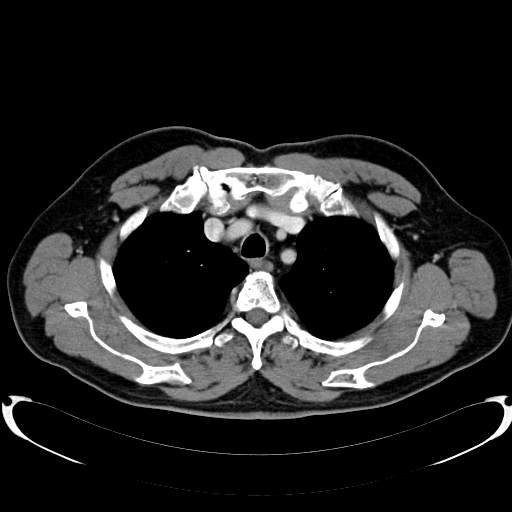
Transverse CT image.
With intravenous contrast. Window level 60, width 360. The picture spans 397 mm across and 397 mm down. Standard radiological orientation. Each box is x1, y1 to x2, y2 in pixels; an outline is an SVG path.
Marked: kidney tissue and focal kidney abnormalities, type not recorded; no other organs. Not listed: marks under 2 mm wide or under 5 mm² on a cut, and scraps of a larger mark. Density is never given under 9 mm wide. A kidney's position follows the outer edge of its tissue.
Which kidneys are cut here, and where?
The slice lies above the level of the kidneys, by roughly 23 cm; no kidney tissue is cut.
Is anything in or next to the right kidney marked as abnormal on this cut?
No.
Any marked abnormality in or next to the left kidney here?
No.